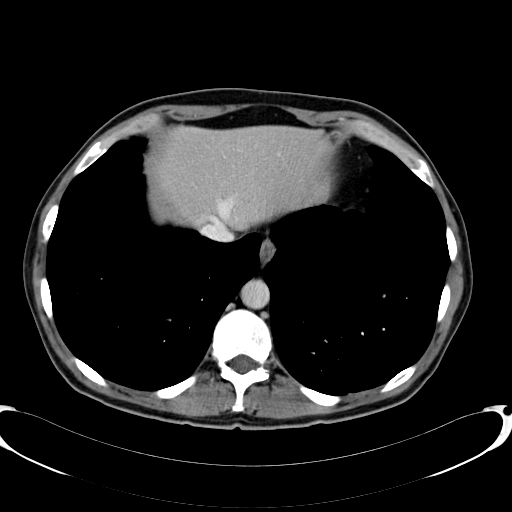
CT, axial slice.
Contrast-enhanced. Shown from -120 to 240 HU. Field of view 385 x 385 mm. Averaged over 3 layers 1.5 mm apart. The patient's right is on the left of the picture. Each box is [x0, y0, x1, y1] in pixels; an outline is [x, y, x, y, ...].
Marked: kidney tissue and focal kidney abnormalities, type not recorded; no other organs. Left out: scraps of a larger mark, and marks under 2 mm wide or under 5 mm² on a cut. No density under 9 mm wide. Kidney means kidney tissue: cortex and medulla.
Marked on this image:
This slice is roughly 5 cm above the level of the kidneys and shows no kidney.